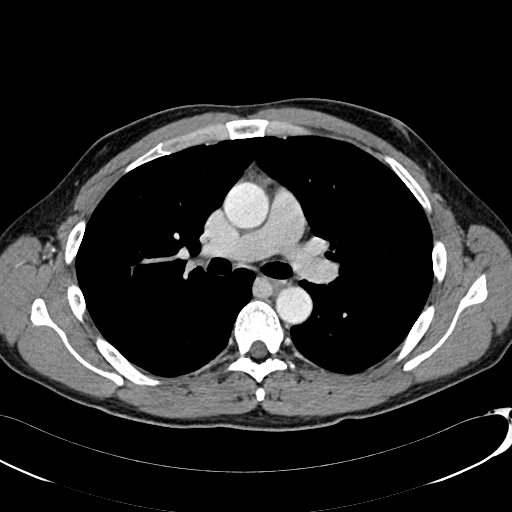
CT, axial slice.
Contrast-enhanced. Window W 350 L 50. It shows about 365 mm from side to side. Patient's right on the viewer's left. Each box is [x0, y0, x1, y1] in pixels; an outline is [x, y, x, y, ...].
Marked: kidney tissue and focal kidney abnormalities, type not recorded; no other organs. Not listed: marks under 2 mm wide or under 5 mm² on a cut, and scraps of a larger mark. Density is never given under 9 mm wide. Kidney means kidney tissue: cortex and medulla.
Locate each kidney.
The slice lies above the level of the kidneys, by roughly 17 cm; no kidney tissue is cut.
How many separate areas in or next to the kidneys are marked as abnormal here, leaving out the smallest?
None.